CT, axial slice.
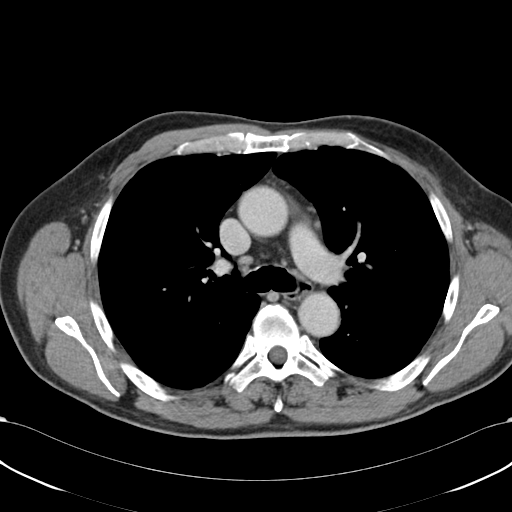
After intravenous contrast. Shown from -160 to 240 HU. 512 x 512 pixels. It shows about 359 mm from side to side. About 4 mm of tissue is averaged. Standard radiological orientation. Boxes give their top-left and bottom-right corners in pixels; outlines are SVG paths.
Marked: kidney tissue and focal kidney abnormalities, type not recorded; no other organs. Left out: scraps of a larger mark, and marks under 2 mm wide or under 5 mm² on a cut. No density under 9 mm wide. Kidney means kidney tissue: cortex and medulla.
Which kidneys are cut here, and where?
No kidney is on this slice, which lies roughly 19 cm above the level of the kidneys.
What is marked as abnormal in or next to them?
None.